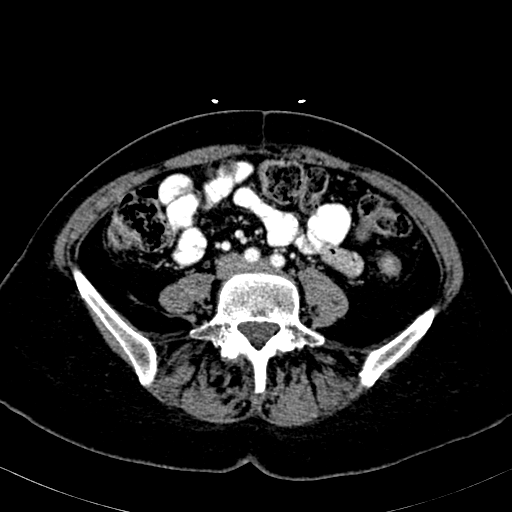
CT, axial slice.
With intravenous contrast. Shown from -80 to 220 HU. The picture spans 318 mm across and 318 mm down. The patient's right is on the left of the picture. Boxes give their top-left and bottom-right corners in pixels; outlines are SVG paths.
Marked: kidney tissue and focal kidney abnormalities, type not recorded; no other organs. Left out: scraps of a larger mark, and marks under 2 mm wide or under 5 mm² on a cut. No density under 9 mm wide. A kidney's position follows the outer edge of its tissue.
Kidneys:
No kidney is on this slice, which lies roughly 5 cm below the level of the kidneys.